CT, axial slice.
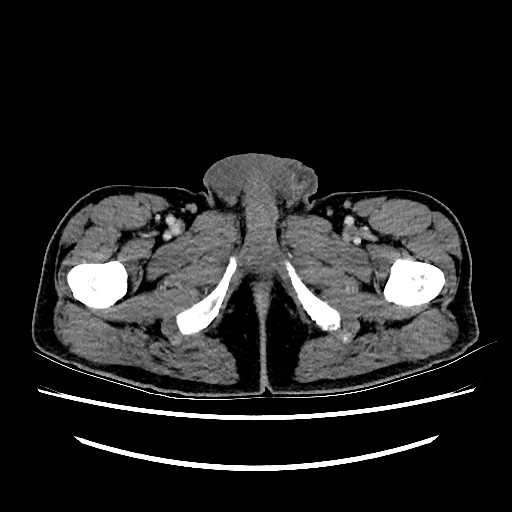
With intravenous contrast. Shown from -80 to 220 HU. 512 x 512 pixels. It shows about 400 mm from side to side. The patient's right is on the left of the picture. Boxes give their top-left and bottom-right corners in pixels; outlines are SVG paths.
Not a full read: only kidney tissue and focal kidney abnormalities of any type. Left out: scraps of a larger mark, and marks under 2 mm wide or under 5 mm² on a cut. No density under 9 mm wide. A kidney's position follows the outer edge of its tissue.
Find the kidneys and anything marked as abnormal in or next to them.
No kidney is on this slice, which lies about 23 cm below the level of the kidneys.